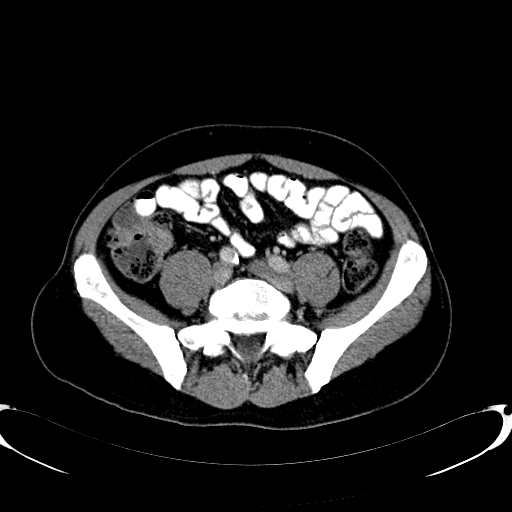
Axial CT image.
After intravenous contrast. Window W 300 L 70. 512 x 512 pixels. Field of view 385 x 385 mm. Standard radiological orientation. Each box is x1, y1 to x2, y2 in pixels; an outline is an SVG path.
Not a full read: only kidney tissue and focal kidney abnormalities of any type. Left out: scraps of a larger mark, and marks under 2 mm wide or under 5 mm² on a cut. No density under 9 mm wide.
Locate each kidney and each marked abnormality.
The slice lies below the level of the kidneys, by about 5 cm; no kidney tissue is cut.